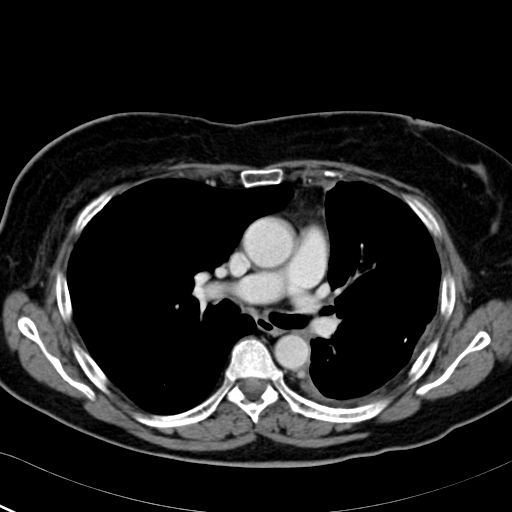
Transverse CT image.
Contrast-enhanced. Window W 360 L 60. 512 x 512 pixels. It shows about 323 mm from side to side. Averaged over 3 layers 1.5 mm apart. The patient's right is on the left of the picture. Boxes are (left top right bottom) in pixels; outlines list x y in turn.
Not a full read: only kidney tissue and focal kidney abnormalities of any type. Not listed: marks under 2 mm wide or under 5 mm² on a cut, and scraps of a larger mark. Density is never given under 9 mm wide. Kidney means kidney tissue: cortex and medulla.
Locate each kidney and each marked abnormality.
The slice lies above the level of the kidneys, by roughly 15 cm; no kidney tissue is cut.